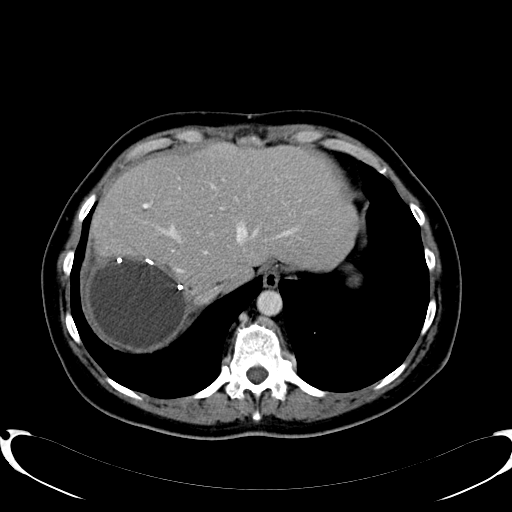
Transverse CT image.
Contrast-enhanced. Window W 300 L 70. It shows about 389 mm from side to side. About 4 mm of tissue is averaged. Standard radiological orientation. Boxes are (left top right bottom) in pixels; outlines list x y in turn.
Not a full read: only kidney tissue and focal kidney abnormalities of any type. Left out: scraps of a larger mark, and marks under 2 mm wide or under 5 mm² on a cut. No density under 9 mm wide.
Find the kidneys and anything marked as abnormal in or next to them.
The slice lies above the level of the kidneys, by about 3 cm; no kidney tissue is cut.